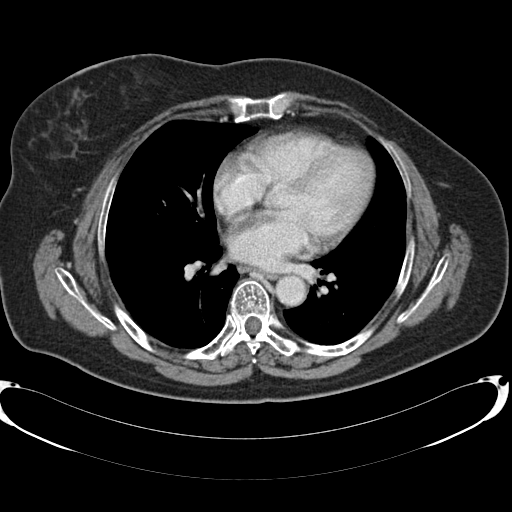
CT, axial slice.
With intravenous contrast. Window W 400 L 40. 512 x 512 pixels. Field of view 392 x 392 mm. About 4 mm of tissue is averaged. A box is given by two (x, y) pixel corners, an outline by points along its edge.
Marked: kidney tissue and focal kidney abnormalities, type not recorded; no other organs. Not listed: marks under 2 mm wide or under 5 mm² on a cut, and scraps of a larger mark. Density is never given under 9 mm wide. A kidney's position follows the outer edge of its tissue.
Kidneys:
The slice lies above the level of the kidneys, by roughly 11 cm; no kidney tissue is cut.